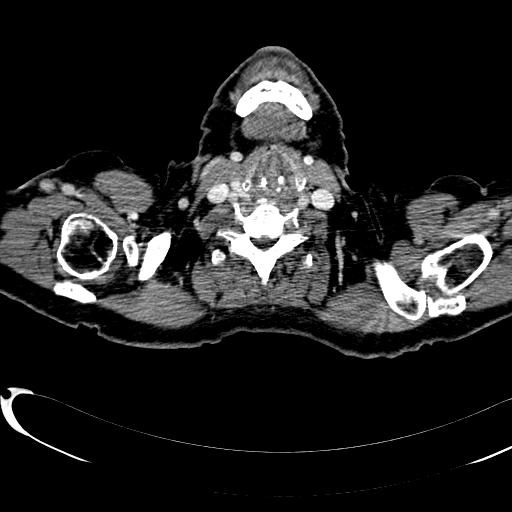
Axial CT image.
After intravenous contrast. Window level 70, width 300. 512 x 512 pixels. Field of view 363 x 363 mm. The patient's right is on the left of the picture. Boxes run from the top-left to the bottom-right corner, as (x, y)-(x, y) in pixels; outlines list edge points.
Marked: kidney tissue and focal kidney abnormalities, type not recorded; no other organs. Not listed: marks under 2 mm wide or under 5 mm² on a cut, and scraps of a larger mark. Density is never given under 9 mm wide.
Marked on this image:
No kidney is on this slice, which lies roughly 27 cm above the level of the kidneys.